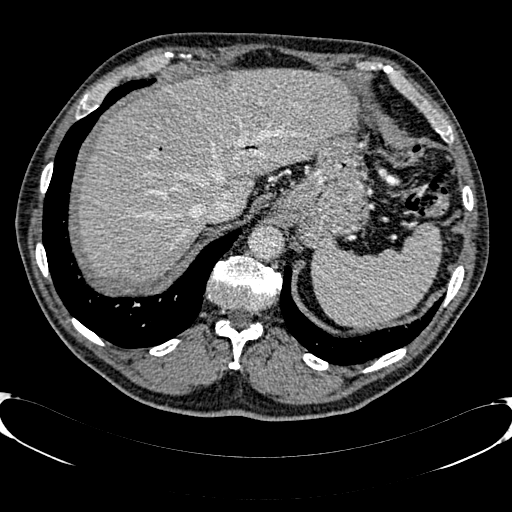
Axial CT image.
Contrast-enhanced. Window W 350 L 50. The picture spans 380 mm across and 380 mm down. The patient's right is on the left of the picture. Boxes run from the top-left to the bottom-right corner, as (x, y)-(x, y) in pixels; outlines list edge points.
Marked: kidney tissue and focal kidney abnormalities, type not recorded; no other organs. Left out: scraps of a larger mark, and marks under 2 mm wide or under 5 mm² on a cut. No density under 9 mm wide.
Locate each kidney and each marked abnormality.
This slice is roughly 3 cm above the level of the kidneys and shows no kidney.